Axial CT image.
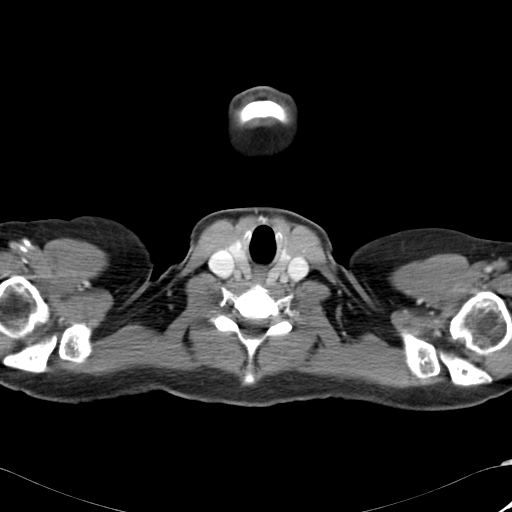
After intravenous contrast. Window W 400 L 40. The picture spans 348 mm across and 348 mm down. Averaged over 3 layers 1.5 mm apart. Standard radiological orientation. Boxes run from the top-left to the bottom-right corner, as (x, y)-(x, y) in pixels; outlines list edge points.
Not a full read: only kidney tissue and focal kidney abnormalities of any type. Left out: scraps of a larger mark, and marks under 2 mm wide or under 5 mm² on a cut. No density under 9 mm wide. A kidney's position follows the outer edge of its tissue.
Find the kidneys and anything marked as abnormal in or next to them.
This slice is about 28 cm above the level of the kidneys and shows no kidney.